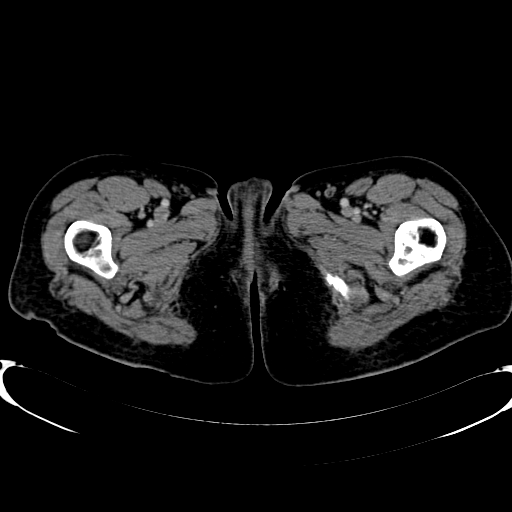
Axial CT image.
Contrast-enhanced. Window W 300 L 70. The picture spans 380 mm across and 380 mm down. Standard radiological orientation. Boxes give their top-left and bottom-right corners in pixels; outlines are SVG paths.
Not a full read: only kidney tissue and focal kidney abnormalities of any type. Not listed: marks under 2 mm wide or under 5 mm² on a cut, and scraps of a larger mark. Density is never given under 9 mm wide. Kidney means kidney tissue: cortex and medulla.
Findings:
No kidney is on this slice, which lies about 22 cm below the level of the kidneys.